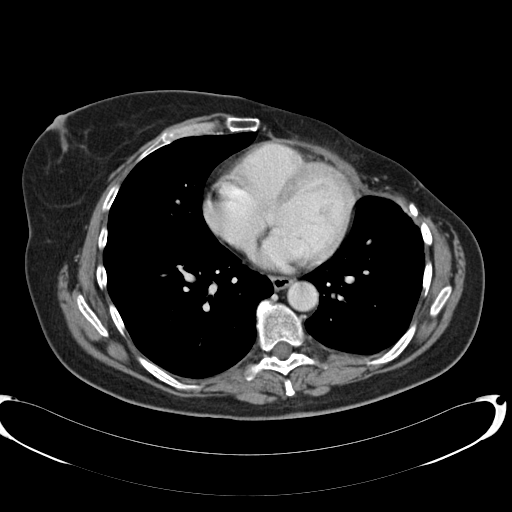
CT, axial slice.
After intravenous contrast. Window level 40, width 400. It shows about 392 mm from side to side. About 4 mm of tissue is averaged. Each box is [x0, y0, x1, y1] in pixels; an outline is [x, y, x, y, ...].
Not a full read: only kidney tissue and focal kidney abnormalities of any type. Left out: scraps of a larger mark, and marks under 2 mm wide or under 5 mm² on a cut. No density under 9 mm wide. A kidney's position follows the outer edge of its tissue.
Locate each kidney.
This slice is roughly 10 cm above the level of the kidneys and shows no kidney.
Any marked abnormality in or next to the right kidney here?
No.
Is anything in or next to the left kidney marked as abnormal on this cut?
No.